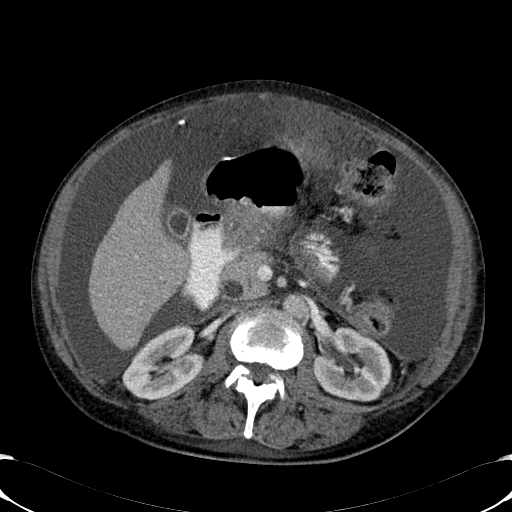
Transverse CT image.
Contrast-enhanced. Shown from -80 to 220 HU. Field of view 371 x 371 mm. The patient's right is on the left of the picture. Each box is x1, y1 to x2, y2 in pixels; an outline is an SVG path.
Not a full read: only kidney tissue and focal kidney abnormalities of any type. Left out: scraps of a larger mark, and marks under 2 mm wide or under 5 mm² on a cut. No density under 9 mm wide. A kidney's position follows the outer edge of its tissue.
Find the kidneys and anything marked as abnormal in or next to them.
The right renal parenchyma is at x1=121 y1=324 x2=205 y2=401, cut through its middle third. Left kidney x1=313 y1=325 x2=393 y2=403, at the level of its middle third.
No lesion is recorded in either kidney on this cut.